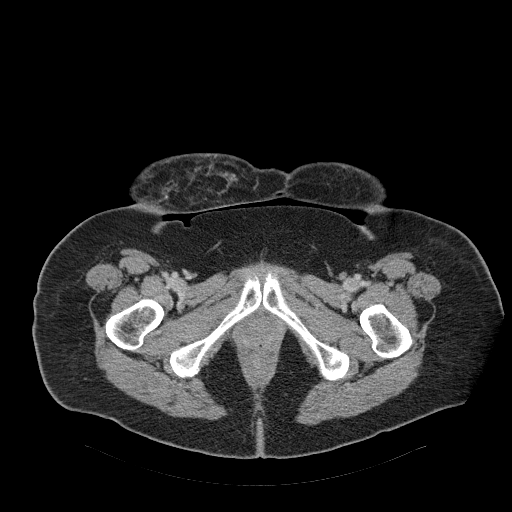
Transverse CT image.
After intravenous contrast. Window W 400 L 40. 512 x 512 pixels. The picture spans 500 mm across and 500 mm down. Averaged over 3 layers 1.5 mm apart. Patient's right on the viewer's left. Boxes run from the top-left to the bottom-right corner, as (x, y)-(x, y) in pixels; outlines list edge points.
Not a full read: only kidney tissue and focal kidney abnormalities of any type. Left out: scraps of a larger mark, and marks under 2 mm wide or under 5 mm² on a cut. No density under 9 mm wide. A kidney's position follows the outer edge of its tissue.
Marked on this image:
The slice lies below the level of the kidneys, by about 25 cm; no kidney tissue is cut.